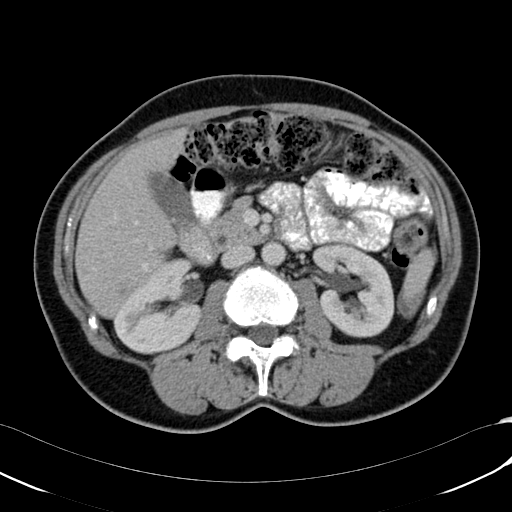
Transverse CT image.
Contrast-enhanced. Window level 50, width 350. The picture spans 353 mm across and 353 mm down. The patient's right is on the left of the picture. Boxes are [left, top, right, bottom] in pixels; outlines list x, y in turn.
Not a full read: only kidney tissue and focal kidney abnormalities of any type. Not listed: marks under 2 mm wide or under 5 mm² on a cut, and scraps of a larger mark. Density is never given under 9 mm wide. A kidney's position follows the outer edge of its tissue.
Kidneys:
Right kidney tissue: outline [179, 259, 185, 259, 189, 261, 191, 264, 191, 269, 183, 276, 179, 285, 180, 298, 172, 301, 170, 295, 169, 297, 156, 300, 152, 304, 147, 304, 145, 306, 145, 308, 152, 315, 156, 313, 165, 315, 168, 318, 171, 318, 180, 309, 187, 306, 197, 305, 200, 308, 200, 315, 197, 324, 189, 338, 183, 343, 173, 348, 153, 353, 140, 353, 135, 351, 126, 345, 117, 335, 114, 324, 116, 314, 119, 311, 123, 303, 124, 307, 129, 299, 164, 265, 171, 261], cut through its interpolar region. Left kidney tissue: outline [330, 245, 350, 246, 375, 260, 387, 272, 389, 279, 391, 281, 394, 296, 394, 312, 391, 320, 380, 333, 373, 336, 359, 336, 346, 333, 336, 326, 324, 312, 321, 297, 326, 291, 332, 290, 337, 293, 340, 299, 340, 304, 343, 311, 346, 314, 348, 315, 353, 312, 362, 313, 364, 310, 364, 306, 359, 301, 359, 293, 361, 291, 367, 291, 369, 289, 368, 284, 362, 282, 361, 278, 358, 275, 358, 276, 353, 272, 349, 272, 341, 262, 334, 263, 333, 264, 336, 266, 333, 269, 334, 272, 332, 273, 321, 268, 317, 264, 314, 259, 315, 251, 321, 247], at the level of its interpolar region.
No focal abnormality is recorded in either kidney on this cut.